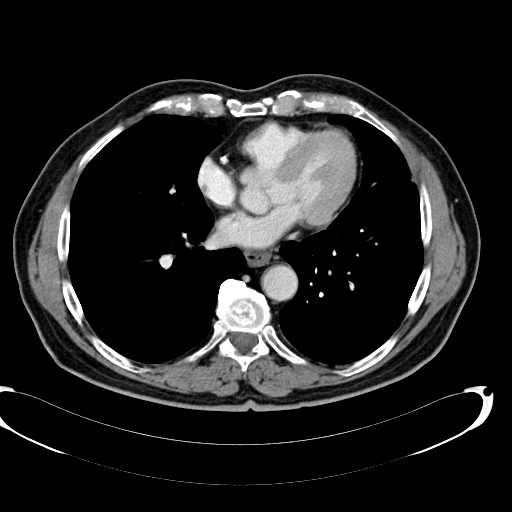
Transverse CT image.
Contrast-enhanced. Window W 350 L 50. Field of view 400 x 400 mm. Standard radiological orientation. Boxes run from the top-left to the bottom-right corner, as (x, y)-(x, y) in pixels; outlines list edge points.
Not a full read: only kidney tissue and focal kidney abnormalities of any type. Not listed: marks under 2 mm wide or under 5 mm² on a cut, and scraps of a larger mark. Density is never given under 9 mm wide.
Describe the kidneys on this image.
The slice lies above the level of the kidney, by roughly 12 cm; no kidney tissue is cut.